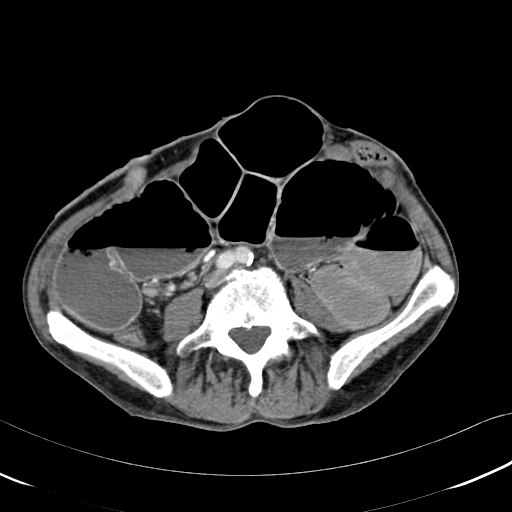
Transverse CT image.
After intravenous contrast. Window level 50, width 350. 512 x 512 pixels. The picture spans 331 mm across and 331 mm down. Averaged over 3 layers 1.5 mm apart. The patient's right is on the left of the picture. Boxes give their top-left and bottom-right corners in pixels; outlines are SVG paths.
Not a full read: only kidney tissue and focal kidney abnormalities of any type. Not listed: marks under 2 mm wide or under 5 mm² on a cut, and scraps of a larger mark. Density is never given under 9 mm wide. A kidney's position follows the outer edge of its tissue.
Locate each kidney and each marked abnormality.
No kidney is on this slice, which lies about 6 cm below the level of the kidneys.